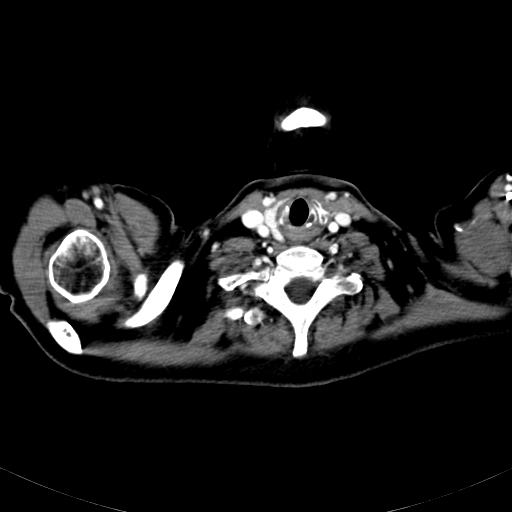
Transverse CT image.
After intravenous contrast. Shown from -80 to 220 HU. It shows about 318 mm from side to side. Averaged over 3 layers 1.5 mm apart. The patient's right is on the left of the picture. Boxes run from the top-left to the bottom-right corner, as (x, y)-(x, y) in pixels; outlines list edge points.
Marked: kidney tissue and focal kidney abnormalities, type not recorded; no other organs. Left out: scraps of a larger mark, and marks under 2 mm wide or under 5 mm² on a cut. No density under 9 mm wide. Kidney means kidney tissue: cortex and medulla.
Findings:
The slice lies above the level of the kidneys, by about 26 cm; no kidney tissue is cut.